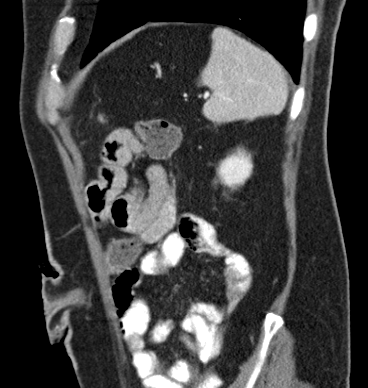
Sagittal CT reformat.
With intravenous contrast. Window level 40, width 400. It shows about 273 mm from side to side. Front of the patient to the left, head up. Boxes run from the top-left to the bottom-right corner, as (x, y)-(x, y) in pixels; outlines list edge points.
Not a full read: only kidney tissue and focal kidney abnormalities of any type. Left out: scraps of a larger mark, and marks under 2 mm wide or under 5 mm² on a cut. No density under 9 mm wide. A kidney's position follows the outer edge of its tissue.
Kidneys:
Left kidney tissue: outline (239, 151) (247, 154) (250, 157) (253, 164) (253, 169) (250, 176) (242, 185) (231, 188) (226, 186) (223, 183) (219, 176) (219, 168) (225, 159).
No focal abnormality is marked in the left kidney on this image.